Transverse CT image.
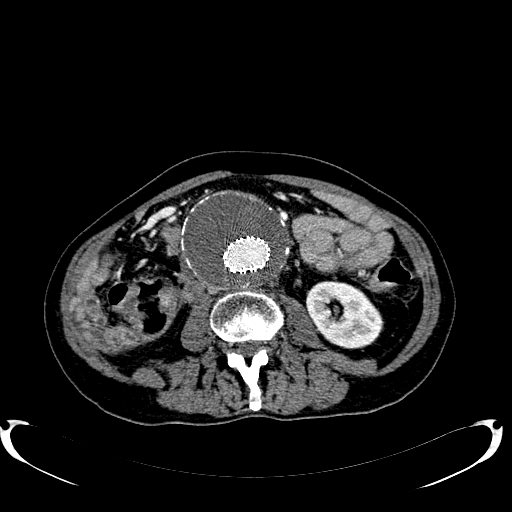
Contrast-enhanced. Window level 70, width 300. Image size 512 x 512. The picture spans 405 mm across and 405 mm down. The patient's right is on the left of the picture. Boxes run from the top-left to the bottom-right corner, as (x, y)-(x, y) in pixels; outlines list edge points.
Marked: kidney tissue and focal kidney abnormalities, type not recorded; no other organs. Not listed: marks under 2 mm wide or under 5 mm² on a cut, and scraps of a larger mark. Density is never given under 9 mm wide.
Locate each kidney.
The right renal fossa holds no kidney. Left kidney (305, 280)-(385, 350), at the level of its lower pole.
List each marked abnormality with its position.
No focal abnormality is marked in the left kidney on this image.